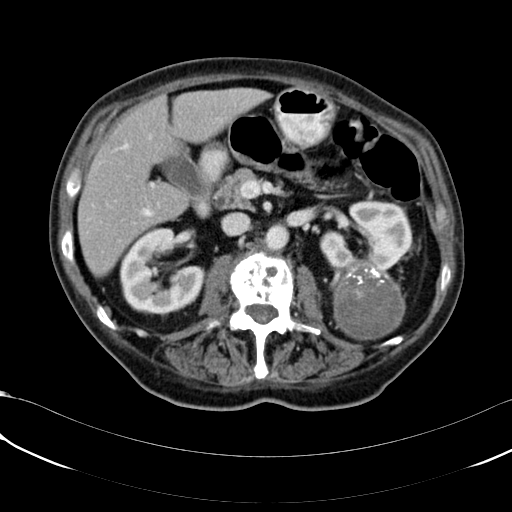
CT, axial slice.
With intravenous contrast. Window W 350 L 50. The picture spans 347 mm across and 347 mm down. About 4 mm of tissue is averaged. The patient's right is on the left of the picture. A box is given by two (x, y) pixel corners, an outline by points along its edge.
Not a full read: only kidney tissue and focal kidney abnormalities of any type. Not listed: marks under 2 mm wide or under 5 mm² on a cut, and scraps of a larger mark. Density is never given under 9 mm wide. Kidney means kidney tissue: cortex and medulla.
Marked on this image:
Right kidney tissue: outline (156, 229) (171, 229) (171, 231) (174, 233) (174, 246) (173, 249) (171, 249) (170, 251) (163, 252) (159, 255) (154, 255) (152, 260) (149, 262) (148, 266) (152, 271) (151, 279) (153, 282) (161, 286) (162, 288) (169, 288) (171, 285) (171, 279) (180, 270) (185, 269) (186, 267) (201, 267) (204, 270) (204, 279) (202, 280) (202, 286) (195, 300) (180, 308) (179, 310) (171, 311) (167, 314) (155, 314) (151, 313) (150, 311) (137, 310) (136, 308) (134, 308) (129, 302) (125, 300) (124, 290) (122, 289) (121, 282) (121, 266) (125, 255) (130, 251) (134, 243) (141, 239) (143, 236) (147, 235) (149, 232) (152, 232), at the level of its middle third. Left kidney tissue: outline (361, 203) (393, 204) (401, 208) (401, 212) (401, 213) (403, 211) (403, 215) (407, 217) (407, 221) (412, 235) (410, 249) (408, 252) (408, 249) (407, 249) (407, 252) (397, 261) (387, 273) (368, 263) (359, 263) (350, 266) (342, 274) (338, 274) (332, 268) (331, 263) (323, 255) (321, 251) (323, 239) (327, 235) (339, 235) (343, 239) (345, 244) (353, 252) (354, 255) (359, 258) (363, 257) (373, 248) (374, 243) (370, 235) (366, 231) (360, 229) (350, 212) (351, 208) (355, 205) (354, 204).
Lesion of the left kidney, 52 x 49 mm, outline (358, 263) (369, 263) (385, 272) (397, 285) (401, 295) (405, 300) (405, 313) (400, 325) (392, 331) (375, 339) (358, 339) (352, 338) (344, 334) (338, 327) (335, 318) (333, 301) (333, 292) (335, 285) (341, 274) (349, 266); about 45 HU inside, darker than the nearby kidney tissue (about 100 HU).
No lesion is recorded in the right kidney on this cut.